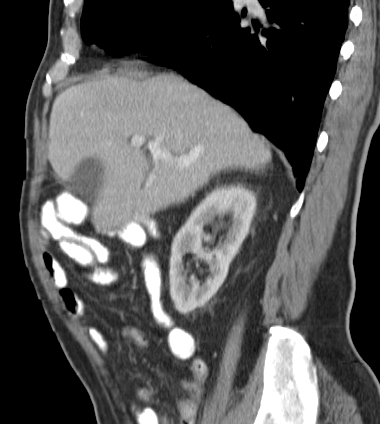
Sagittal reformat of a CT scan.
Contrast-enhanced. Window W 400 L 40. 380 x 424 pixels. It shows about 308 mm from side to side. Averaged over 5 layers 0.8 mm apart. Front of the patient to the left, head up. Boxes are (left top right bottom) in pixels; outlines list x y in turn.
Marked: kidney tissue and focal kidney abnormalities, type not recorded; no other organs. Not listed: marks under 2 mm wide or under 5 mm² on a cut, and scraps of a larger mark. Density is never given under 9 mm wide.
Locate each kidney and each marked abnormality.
Right kidney tissue: outline (221 185 248 187 252 192 255 193 256 208 251 219 246 238 242 243 239 251 235 253 236 257 230 265 226 279 217 294 208 302 193 312 189 314 182 314 175 309 170 296 169 276 171 266 169 262 171 256 171 244 199 202 215 187).
No focal lesion is recorded in the right kidney on this cut.